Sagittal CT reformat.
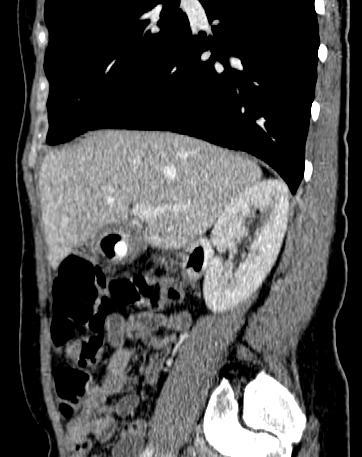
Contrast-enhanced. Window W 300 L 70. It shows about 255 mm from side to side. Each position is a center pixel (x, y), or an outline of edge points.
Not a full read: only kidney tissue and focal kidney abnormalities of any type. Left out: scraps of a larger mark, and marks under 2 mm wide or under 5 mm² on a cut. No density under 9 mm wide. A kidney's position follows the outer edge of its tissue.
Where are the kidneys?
Right kidney tissue: outline (266, 179) (280, 179) (286, 185) (289, 191) (289, 214) (287, 219) (287, 229) (283, 237) (283, 242) (280, 247) (278, 256) (270, 269) (269, 274) (249, 301) (246, 303) (242, 303) (235, 310) (227, 310) (225, 312) (213, 312) (206, 305) (205, 298) (203, 295) (205, 270) (209, 265) (209, 260) (211, 258) (221, 258) (224, 267) (230, 273) (232, 273) (241, 263) (246, 254) (249, 252) (249, 245) (255, 237) (256, 233) (261, 230) (263, 219) (262, 213) (257, 209) (254, 209) (250, 212) (243, 222) (243, 232) (239, 234) (236, 244) (224, 250) (219, 250) (218, 247) (212, 241) (212, 229) (215, 226) (216, 220) (219, 218) (225, 206) (231, 201) (231, 199) (236, 194) (239, 194) (242, 190) (250, 185) (254, 185).
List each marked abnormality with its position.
The right kidney shows no marked focal lesion here.